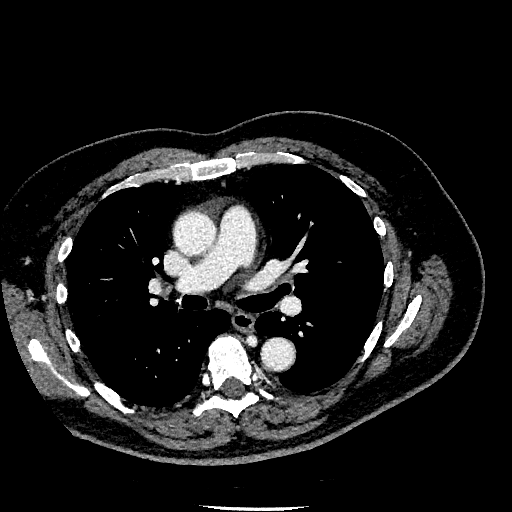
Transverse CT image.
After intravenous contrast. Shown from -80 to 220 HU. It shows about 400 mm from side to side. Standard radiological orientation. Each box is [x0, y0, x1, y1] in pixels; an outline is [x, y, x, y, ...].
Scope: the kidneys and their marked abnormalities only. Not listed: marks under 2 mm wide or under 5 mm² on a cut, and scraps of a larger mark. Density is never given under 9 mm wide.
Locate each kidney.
No kidney is on this slice, which lies roughly 13 cm above the level of the kidney.
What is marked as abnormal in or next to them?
None.